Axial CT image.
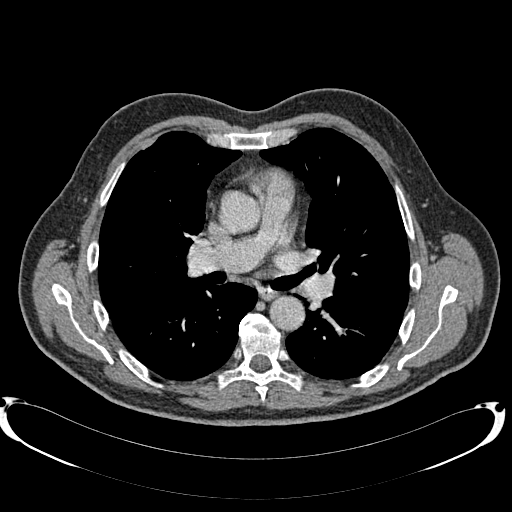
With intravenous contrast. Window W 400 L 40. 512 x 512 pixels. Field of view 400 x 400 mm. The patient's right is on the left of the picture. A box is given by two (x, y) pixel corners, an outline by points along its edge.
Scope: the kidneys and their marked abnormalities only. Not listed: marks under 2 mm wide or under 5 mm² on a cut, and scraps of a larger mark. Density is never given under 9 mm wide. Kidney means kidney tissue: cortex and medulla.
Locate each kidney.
No kidney is on this slice, which lies roughly 13 cm above the level of the kidneys.
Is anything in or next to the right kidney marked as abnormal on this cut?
No.
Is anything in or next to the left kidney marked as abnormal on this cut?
No.